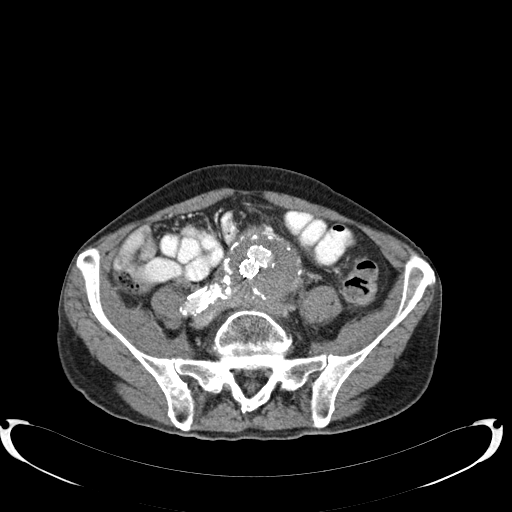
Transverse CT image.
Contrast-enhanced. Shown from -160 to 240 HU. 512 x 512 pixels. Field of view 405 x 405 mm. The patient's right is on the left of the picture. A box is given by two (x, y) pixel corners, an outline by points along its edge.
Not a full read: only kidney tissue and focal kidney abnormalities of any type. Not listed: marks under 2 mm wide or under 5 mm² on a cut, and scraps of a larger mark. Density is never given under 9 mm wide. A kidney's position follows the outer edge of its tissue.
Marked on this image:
The slice lies below the level of the kidney, by about 5 cm; no kidney tissue is cut.